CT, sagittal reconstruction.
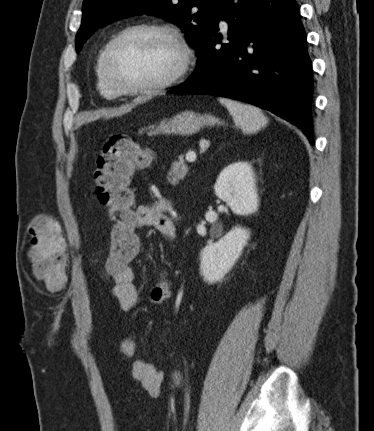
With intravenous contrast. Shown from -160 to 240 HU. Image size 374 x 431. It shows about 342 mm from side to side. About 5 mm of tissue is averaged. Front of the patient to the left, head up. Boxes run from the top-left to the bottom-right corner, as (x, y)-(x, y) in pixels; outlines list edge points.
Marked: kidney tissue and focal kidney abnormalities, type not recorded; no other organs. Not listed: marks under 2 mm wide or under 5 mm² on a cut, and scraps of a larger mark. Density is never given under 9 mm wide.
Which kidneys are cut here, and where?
Left kidney tissue: in two parts, outline (237, 225) (248, 227) (247, 243) (241, 253) (241, 257) (231, 271) (221, 281) (215, 284) (206, 283) (202, 279) (201, 265) (199, 262) (202, 247) (215, 243) (232, 227) and outline (234, 162) (248, 162) (255, 172) (257, 182) (257, 195) (259, 201) (258, 207) (251, 214) (238, 215) (233, 213) (231, 209) (219, 199) (214, 190) (214, 184) (219, 173) (223, 168).
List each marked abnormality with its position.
No abnormality is recorded in the left kidney on this cut.